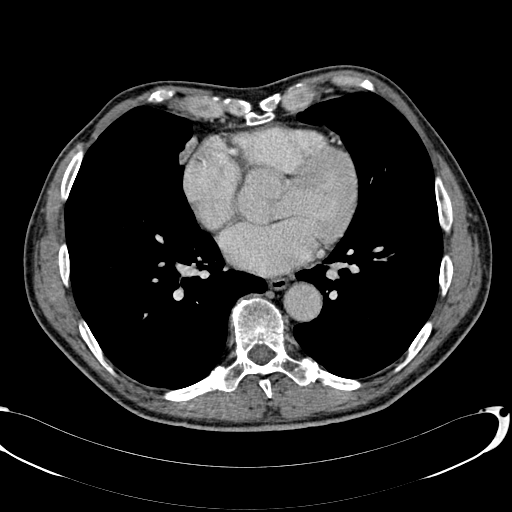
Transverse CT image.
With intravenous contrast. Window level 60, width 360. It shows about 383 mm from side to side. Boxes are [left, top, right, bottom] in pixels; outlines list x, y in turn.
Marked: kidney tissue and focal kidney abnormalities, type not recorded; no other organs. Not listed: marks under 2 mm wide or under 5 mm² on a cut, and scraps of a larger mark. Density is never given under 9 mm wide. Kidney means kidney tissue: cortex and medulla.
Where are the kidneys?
This slice is roughly 11 cm above the level of the kidneys and shows no kidney.
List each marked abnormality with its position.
None.